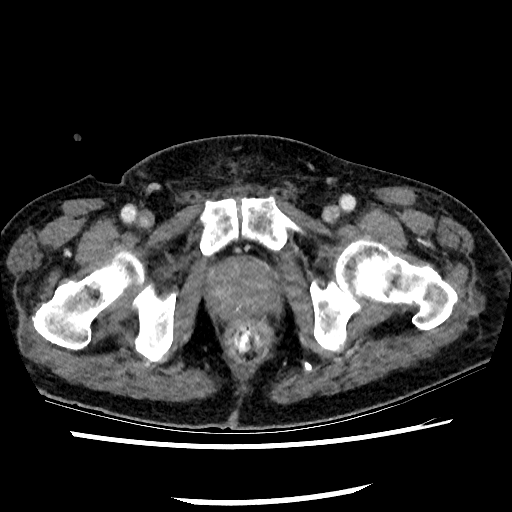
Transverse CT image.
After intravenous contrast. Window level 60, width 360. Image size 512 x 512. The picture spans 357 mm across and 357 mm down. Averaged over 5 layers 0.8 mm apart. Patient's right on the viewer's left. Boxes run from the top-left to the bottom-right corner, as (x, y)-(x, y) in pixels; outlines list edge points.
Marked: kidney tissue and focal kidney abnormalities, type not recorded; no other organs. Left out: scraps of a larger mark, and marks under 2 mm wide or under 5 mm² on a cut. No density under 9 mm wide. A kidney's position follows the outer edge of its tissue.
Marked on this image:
This slice is about 13 cm below the level of the kidneys and shows no kidney.